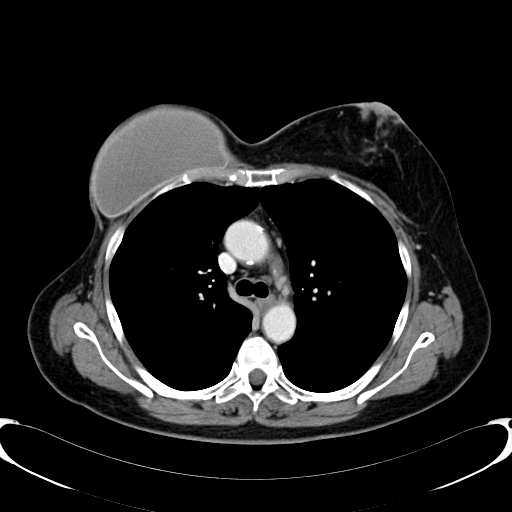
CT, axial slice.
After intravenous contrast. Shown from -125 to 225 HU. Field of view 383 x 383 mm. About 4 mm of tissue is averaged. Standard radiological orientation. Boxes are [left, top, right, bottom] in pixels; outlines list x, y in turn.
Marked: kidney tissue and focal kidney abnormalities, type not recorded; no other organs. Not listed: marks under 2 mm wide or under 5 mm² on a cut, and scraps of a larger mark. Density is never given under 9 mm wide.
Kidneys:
No kidney is on this slice, which lies roughly 18 cm above the level of the kidneys.